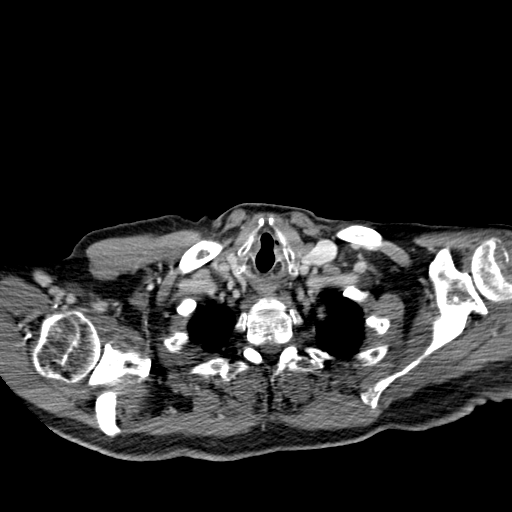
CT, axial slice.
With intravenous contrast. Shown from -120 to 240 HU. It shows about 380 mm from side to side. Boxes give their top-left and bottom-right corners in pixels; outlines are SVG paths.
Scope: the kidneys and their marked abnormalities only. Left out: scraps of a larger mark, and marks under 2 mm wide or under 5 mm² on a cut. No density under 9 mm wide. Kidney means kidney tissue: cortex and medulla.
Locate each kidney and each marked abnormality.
The slice lies above the level of the kidney, by about 26 cm; no kidney tissue is cut.